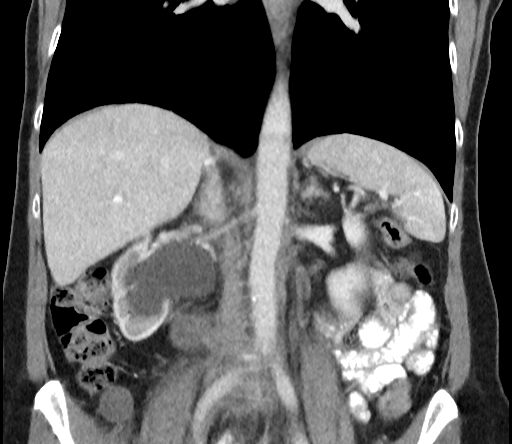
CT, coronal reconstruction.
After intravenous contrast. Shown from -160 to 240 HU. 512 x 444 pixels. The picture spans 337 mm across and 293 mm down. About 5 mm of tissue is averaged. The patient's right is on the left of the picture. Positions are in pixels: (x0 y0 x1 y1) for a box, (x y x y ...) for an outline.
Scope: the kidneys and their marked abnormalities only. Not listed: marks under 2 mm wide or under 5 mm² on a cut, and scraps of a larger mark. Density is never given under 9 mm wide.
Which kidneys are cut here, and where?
Right kidney tissue: (109 233 173 344). Left kidney tissue: in two parts, outline (358 264 364 267 366 274 366 290 360 297 360 308 359 310 339 308 334 304 330 294 328 286 330 277 337 271 344 270 350 266) and outline (347 216 357 216 363 222 365 227 366 240 360 248 356 248 352 246 346 238 344 230 344 221).
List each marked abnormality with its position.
No focal abnormality is marked in either kidney on this image.